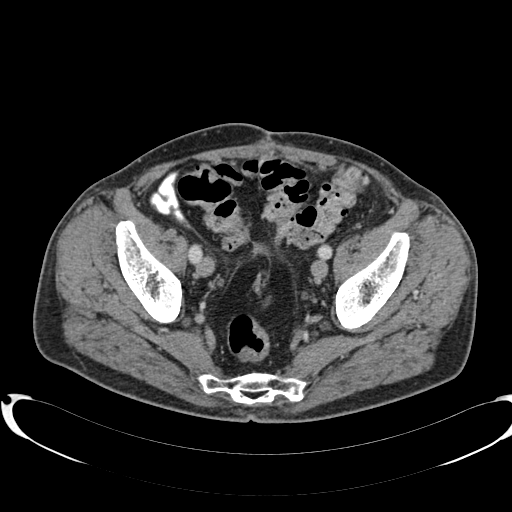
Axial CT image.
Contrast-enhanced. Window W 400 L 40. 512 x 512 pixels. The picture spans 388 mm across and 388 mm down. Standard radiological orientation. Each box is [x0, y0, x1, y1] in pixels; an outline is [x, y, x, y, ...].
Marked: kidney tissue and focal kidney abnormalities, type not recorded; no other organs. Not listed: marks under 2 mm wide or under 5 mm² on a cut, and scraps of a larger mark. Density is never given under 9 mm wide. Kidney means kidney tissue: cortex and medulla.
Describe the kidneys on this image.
The slice lies below the level of the kidneys, by roughly 10 cm; no kidney tissue is cut.